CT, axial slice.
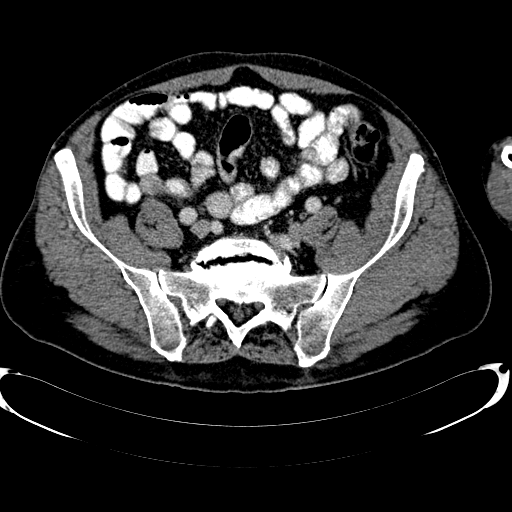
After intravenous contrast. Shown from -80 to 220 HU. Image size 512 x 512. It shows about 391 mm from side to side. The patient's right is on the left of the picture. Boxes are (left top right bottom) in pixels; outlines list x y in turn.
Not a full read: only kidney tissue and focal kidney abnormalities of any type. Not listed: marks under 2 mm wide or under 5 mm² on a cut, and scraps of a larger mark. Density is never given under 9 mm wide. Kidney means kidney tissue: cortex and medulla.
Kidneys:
This slice is roughly 7 cm below the level of the kidneys and shows no kidney.